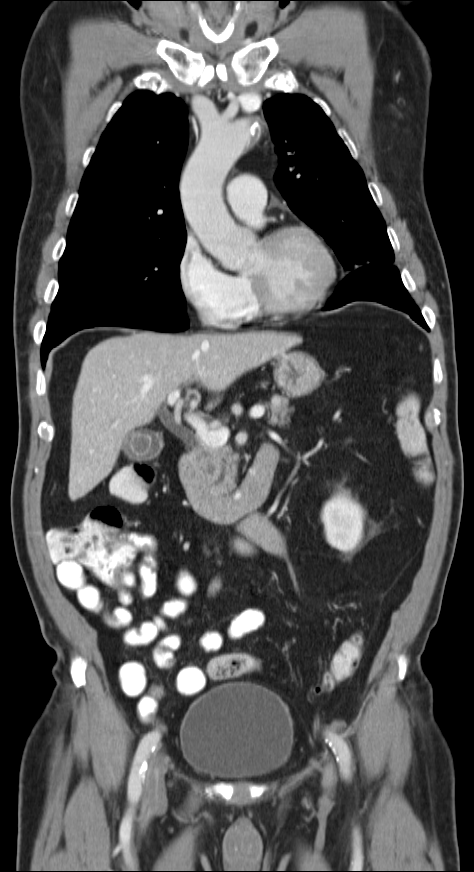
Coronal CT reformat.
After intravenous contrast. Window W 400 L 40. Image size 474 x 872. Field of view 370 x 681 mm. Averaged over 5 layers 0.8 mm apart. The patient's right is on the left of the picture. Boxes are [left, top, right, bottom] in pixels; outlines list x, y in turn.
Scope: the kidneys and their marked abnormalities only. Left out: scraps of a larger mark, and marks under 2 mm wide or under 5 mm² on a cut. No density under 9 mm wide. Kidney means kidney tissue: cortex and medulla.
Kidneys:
The right kidney is not seen on this cut. The left renal parenchyma is at [319, 480, 365, 554].